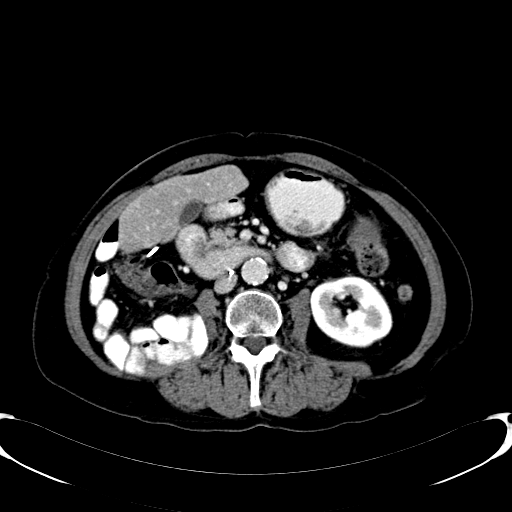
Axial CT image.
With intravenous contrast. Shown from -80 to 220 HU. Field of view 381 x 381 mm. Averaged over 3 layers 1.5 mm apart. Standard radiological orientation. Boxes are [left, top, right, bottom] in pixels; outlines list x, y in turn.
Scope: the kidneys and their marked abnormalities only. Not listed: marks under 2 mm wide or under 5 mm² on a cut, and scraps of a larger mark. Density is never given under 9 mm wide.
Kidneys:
The right renal fossa holds no kidney. Left kidney [309, 275, 393, 349].
No focal abnormality is marked in the left kidney on this image.